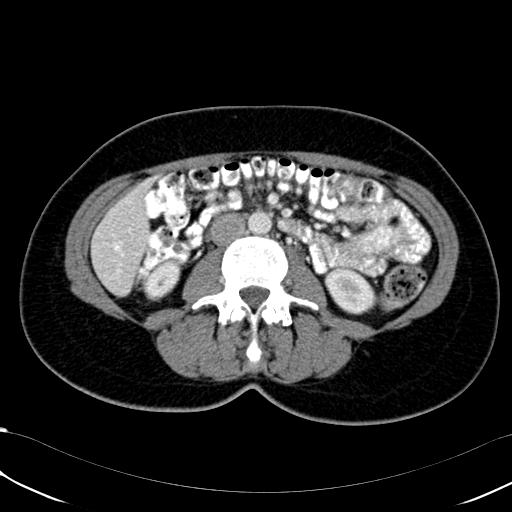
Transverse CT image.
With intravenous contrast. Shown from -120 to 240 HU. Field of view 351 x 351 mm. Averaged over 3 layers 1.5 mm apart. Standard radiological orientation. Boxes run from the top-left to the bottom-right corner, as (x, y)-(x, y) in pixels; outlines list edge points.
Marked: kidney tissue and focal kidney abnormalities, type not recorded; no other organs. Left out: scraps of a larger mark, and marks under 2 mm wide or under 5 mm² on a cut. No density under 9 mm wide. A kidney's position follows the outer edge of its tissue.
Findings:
Right kidney tissue: outline (165, 263) (178, 264) (180, 266) (180, 278) (175, 287) (168, 294) (158, 299) (151, 299) (145, 293) (145, 285) (147, 278) (157, 267), cut through its lower third. Left kidney tissue: outline (335, 268) (350, 268) (351, 270) (356, 271) (358, 274) (360, 274) (369, 283) (373, 290) (373, 295) (375, 298) (373, 299) (373, 305) (368, 311) (363, 312) (362, 314) (352, 314) (351, 312) (344, 311) (335, 302) (333, 297) (331, 296) (330, 291) (328, 290) (327, 285) (325, 284) (325, 277) (328, 275) (330, 271) (334, 270); the slice crosses its lower third.
No abnormality is recorded in either kidney on this cut.